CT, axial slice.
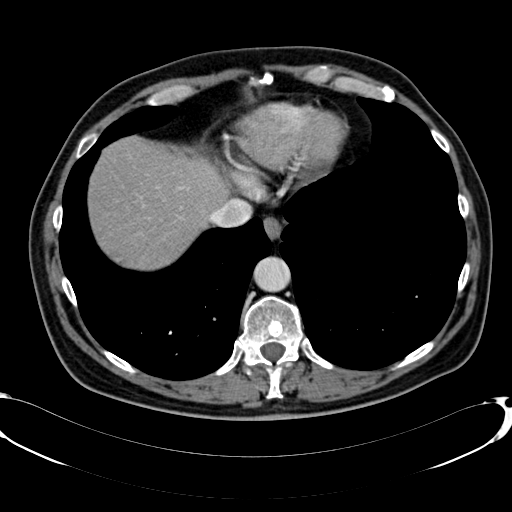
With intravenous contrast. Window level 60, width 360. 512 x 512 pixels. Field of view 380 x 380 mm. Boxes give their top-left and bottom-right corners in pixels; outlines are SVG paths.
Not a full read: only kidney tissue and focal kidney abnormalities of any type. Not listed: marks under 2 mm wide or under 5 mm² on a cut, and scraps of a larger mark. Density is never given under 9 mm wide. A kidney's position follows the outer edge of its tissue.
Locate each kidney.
No kidney is on this slice, which lies roughly 3 cm above the level of the kidneys.
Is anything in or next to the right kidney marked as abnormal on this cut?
No.
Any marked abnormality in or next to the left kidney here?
No.